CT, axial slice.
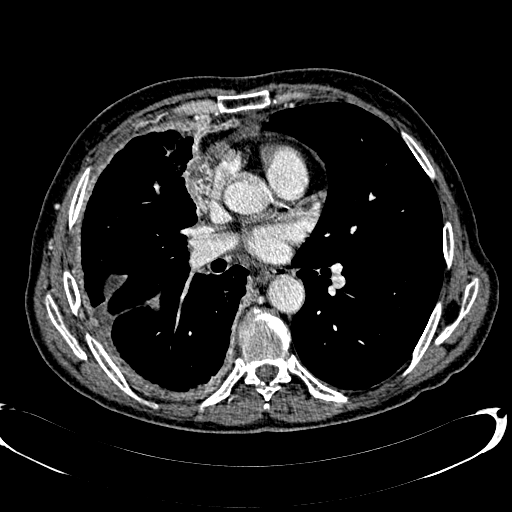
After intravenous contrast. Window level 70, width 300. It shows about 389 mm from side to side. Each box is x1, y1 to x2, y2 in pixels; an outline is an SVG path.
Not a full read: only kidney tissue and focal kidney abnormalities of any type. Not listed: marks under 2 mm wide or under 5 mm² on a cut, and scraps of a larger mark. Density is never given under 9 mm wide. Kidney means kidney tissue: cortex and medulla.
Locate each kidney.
This slice is about 13 cm above the level of the kidney and shows no kidney.
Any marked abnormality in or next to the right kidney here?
No.
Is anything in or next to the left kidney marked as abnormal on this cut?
No.